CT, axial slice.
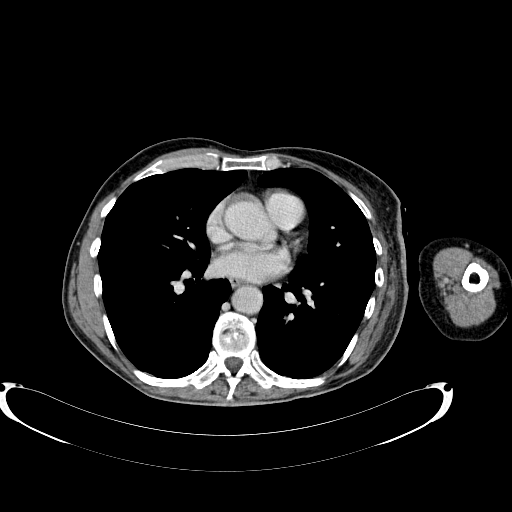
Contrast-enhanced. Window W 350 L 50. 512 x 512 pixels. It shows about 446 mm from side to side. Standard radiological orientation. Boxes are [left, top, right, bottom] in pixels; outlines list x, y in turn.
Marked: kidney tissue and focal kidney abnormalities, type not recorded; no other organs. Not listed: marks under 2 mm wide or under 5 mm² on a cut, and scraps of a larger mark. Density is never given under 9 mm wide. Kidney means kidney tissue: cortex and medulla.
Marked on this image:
This slice is roughly 12 cm above the level of the kidneys and shows no kidney.